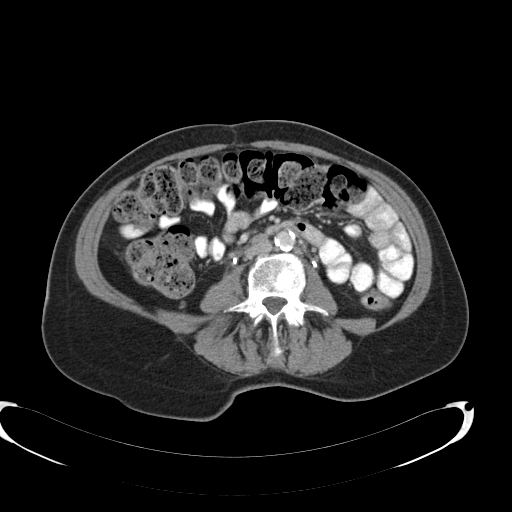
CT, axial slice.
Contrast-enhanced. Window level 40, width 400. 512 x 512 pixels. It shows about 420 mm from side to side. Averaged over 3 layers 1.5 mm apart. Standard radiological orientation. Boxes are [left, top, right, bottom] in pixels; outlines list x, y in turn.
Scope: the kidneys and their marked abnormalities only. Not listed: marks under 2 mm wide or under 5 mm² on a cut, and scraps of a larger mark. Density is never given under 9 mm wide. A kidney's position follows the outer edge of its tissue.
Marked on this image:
No kidney is on this slice, which lies less than 3 cm below the level of the kidneys.